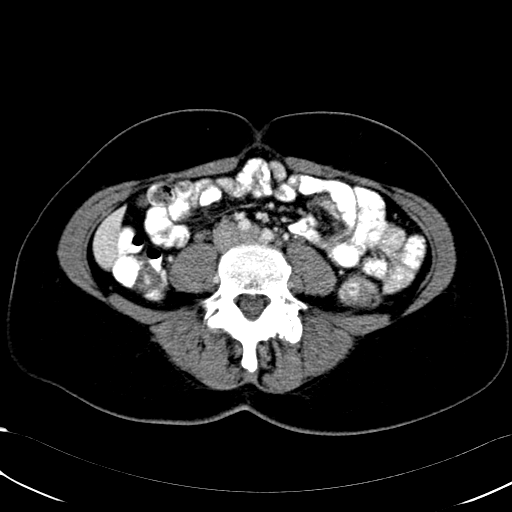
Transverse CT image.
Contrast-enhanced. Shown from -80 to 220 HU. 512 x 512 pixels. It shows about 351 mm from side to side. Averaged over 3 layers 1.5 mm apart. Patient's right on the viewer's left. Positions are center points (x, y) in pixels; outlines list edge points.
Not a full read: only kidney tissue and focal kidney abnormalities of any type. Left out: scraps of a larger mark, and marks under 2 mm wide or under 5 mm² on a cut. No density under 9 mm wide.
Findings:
The slice lies below the level of the kidneys, by about 3 cm; no kidney tissue is cut.